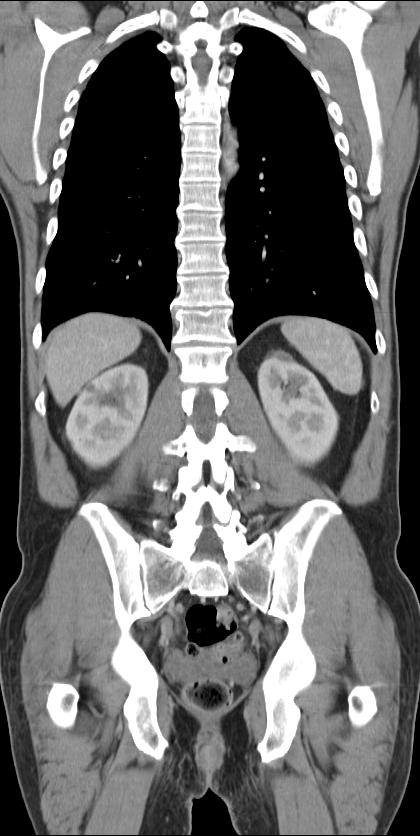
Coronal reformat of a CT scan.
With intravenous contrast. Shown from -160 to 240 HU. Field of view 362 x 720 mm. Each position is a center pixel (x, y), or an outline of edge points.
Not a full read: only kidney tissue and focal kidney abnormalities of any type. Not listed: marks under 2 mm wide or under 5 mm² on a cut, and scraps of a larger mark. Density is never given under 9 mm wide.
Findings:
Right kidney tissue: outline (126, 362) (144, 368) (147, 375) (148, 394) (145, 413) (135, 436) (130, 444) (121, 452) (117, 458) (104, 467) (93, 467) (82, 458) (68, 439) (66, 435) (68, 417) (73, 408) (74, 403) (82, 391) (86, 390) (88, 393) (93, 393) (95, 391) (95, 387) (92, 384) (95, 378) (97, 378) (109, 369). Left kidney tissue: outline (274, 350) (279, 351) (278, 356) (281, 360) (294, 359) (316, 376) (327, 397) (332, 403) (339, 418) (338, 432) (330, 450) (323, 458) (312, 465) (305, 465) (299, 462) (291, 454) (287, 447) (283, 444) (280, 438) (275, 433) (263, 408) (259, 392) (259, 368) (269, 355) (274, 354).
Lesion of the right kidney, lateral upper pole, 11 x 10 mm, at center (89, 388); mean about 40 HU, hypodense to the adjacent parenchyma (95 HU). 12 x 8 mm lesion of the left kidney, upper pole, at center (284, 356).